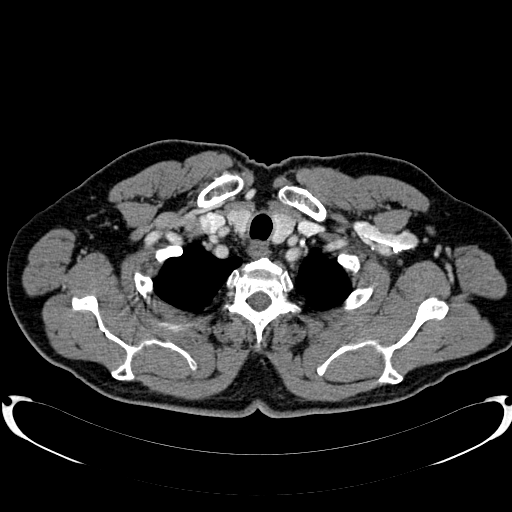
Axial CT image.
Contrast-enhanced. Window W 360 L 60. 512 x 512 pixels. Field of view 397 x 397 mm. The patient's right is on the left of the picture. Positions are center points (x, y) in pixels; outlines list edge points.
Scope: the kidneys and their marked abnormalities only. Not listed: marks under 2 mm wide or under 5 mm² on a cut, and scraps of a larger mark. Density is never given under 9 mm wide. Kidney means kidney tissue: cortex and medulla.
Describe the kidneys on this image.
This slice is about 26 cm above the level of the kidneys and shows no kidney.